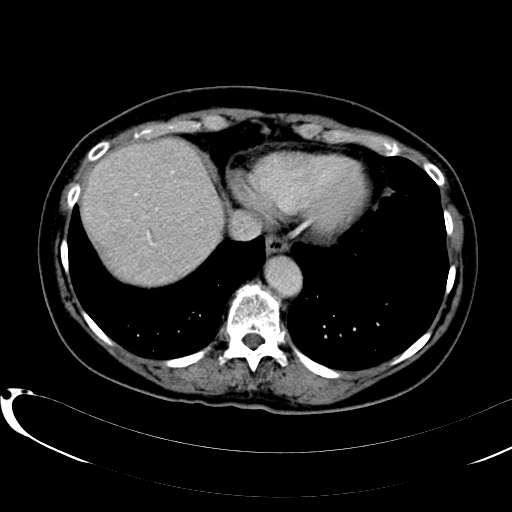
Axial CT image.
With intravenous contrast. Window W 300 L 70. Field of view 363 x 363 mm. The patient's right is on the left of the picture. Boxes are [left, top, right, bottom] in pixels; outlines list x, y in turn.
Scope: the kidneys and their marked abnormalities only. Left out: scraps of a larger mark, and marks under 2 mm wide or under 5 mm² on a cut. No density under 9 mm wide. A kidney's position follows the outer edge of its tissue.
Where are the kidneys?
This slice is roughly 5 cm above the level of the kidneys and shows no kidney.
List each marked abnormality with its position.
None.